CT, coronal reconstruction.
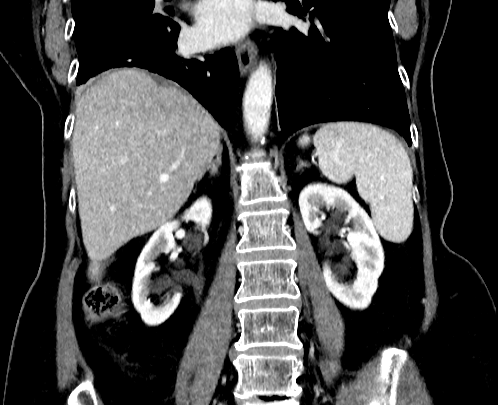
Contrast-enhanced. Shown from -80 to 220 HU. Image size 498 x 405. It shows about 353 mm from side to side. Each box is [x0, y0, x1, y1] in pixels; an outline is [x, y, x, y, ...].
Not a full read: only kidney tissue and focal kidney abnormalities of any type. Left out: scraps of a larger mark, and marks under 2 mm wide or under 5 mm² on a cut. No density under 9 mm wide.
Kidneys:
Right kidney tissue: in two parts, outline [174, 221, 179, 222, 179, 226, 175, 229, 172, 234, 175, 248, 167, 253, 158, 254, 153, 260, 152, 263, 154, 268, 149, 272, 148, 278, 148, 298, 154, 306, 162, 305, 166, 299, 173, 294, 179, 294, 180, 299, 176, 307, 164, 322, 157, 325, 151, 325, 144, 322, 132, 301, 135, 268, 145, 246, 151, 239, 153, 233, 160, 226] and outline [201, 199, 209, 200, 210, 202, 211, 220, 208, 226, 201, 226, 194, 220, 183, 218, 186, 211, 189, 210, 196, 201]. Left kidney tissue: outline [318, 183, 330, 185, 344, 190, 362, 207, 370, 217, 376, 234, 384, 250, 384, 267, 378, 279, 378, 287, 369, 303, 360, 310, 342, 303, 326, 286, 324, 279, 325, 271, 330, 271, 349, 289, 353, 289, 356, 286, 359, 273, 359, 264, 351, 248, 351, 243, 349, 240, 354, 227, 354, 221, 341, 210, 336, 207, 334, 207, 332, 210, 327, 211, 325, 213, 324, 219, 319, 223, 318, 230, 313, 232, 307, 229, 300, 211, 299, 196, 303, 189].
No focal abnormality is marked in either kidney on this image.